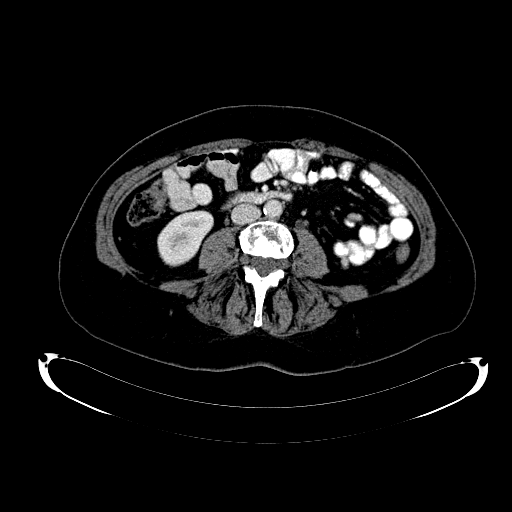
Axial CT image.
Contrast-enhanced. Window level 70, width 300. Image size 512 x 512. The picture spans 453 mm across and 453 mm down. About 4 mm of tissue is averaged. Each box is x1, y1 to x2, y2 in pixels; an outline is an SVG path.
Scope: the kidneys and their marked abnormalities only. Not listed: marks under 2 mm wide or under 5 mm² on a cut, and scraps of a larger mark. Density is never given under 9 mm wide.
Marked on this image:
The right renal parenchyma is at x1=156 y1=209 x2=216 y2=268, at the level of its lower pole. No left kidney on this image.
The right kidney shows no marked focal lesion here.